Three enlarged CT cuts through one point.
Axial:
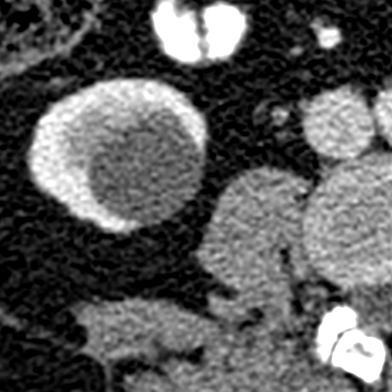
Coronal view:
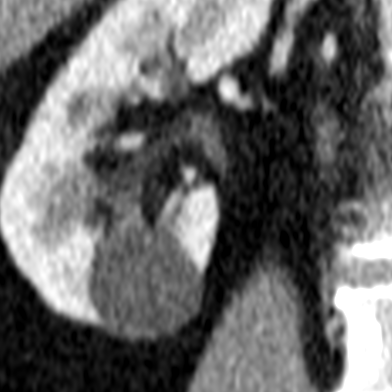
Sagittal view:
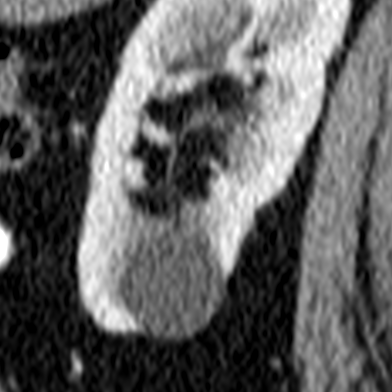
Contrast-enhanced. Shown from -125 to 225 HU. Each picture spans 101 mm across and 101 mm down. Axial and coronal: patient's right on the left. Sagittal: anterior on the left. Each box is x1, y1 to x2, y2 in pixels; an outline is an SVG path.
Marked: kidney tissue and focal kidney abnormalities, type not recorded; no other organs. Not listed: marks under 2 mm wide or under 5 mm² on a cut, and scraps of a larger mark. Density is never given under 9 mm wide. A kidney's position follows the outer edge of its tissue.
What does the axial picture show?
Right kidney tissue: outline M114 78H148L157 85L165 86L195 113L199 127L205 133V151L199 152L192 135L169 112H150L134 125L116 133L91 158V191L94 198L117 217H123L137 224L134 230H115L112 227H106L92 220L86 214L75 210L65 200L48 193L33 175V168L30 165V137L40 120L57 106L79 95H85L88 89L96 87V82H107Z, at the level of its lower pole.
- Focal abnormality of the right kidney, posteromedial part, 30 x 29 mm, at x1=89 y1=110 x2=204 y2=226; attenuation near 10 HU, close to water in density, hypodense to the adjacent parenchyma (155 HU).
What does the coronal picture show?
Right kidney tissue: in two parts, outline M117 0H272V3L264 34L242 57L235 58L228 63H208L205 55L197 47H179L170 44L159 56L149 59L142 67L134 85L120 99L107 126L98 135L87 160L92 182L89 206L94 217L101 223L110 226V231L103 233L95 241L91 252L93 258L90 295L99 322L91 323L64 311L48 300L20 267L6 241L3 230V190L10 165L33 124L45 93L54 84L72 52L85 42L100 16L109 10Z and outline M197 185L211 186L216 197L215 235L202 269L196 266L195 259L165 226L166 205L170 198L176 192L185 191Z (partly outside the picture).
8 x 5 mm focal abnormality of the right kidney, at x1=68 y1=91 x2=89 y2=126.
Focal abnormality of the right kidney, medial lower pole, 32 x 31 mm, at x1=88 y1=224 x2=204 y2=345.
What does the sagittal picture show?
Right kidney tissue: outline M156 0H351L352 2L342 30L341 44L328 61L324 90L310 137L298 154L294 168L280 193L266 203L248 229L229 274H224L218 253L207 236L202 232L194 231L185 223L181 205L199 201L205 197L209 192L214 175L225 164L227 145L232 131L263 83V72L258 66L261 49L258 46L249 48L246 66L235 71L230 65L234 44L230 38L223 39L215 44L195 46L171 65L156 90L142 106L132 146V173L127 183L132 188L133 205L161 223L155 231L142 232L135 237L126 239L123 244L125 259L112 292L123 303L135 320L136 327L141 331L140 336H128L120 331L105 330L82 300L78 282V240L85 228V205L89 191L95 182V158L109 94L120 71V63L126 49L138 25L151 10Z (cut off by the picture's edge).
- Focal abnormality of the right kidney, lower pole, 31 x 28 mm, at x1=110 y1=224 x2=226 y2=344.
The focal abnormality at x1=89 y1=110 x2=204 y2=226 (axial), x1=88 y1=224 x2=204 y2=345 (coronal) and x1=110 y1=224 x2=226 y2=344 (sagittal) is one and the same: right kidney, posteromedial lower pole, 29 x 29 x 30 mm (transverse x AP x craniocaudal).